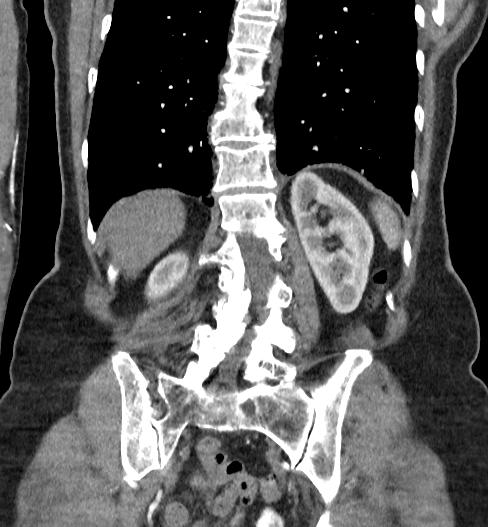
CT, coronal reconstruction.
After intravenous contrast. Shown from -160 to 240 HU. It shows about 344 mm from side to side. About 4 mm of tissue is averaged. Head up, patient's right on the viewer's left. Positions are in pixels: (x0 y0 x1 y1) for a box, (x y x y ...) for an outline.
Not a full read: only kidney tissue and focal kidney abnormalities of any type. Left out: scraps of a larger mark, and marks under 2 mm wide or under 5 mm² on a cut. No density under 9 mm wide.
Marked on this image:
The right renal parenchyma is at (145 251 192 301). The left renal parenchyma is at (289 170 376 314).
No focal abnormality is recorded in either kidney on this cut.